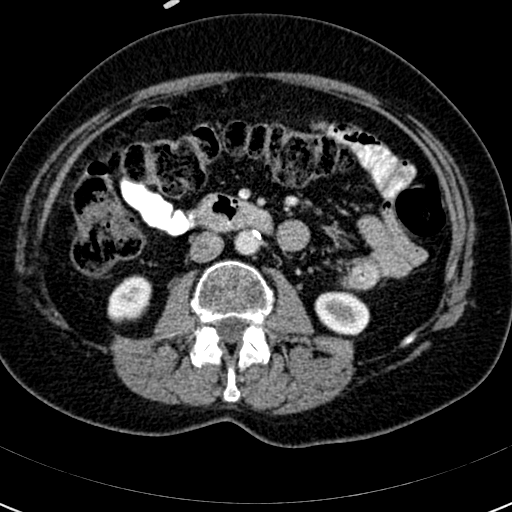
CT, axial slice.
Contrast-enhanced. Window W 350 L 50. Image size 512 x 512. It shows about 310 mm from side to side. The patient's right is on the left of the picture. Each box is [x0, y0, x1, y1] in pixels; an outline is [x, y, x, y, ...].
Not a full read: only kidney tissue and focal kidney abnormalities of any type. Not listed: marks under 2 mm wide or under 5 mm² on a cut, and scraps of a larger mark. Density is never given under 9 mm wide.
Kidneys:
Right kidney [107, 276, 152, 321]; the slice crosses its lower pole. Left kidney [314, 291, 371, 335], at the level of its lower pole.
No focal lesion is recorded in either kidney on this cut.